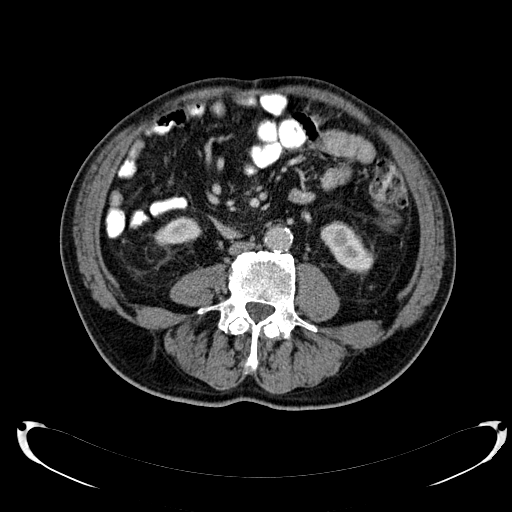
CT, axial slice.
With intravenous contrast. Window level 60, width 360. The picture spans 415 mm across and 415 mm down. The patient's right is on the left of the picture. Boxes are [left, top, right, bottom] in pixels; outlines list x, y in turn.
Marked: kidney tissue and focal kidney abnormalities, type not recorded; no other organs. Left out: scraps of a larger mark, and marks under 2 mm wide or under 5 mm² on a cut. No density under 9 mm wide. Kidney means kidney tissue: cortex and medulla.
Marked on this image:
Right kidney tissue: outline [180, 219, 191, 219, 193, 220, 198, 226, 198, 234, 190, 240, 174, 245, 168, 246, 161, 243, 158, 239, 160, 231, 169, 222], cut through its lower pole. Left kidney tissue: outline [333, 222, 343, 222, 351, 228, 353, 228, 354, 231, 363, 241, 365, 247, 374, 255, 374, 264, 371, 267, 371, 269, 366, 273, 352, 273, 351, 271, 344, 268, 337, 262, 331, 251, 322, 241, 322, 228, 327, 225, 330, 225], at the level of its lower pole.
No focal abnormality is marked in either kidney on this image.